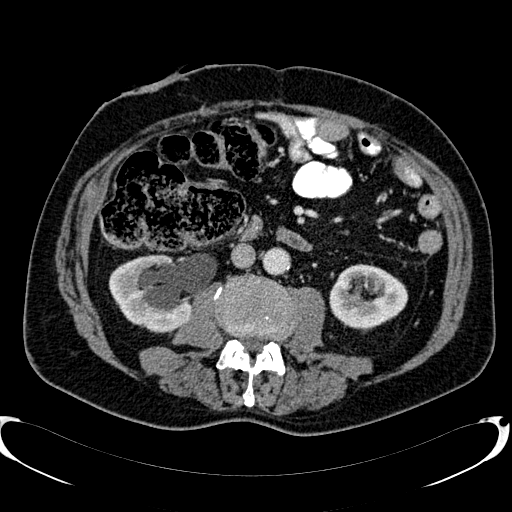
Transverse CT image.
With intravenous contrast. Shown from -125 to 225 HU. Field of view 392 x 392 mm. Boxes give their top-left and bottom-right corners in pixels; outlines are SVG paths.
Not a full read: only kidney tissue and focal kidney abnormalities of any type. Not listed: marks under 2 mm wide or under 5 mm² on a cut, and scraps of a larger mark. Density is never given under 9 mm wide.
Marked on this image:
Right kidney x1=108 y1=254 x2=193 y2=334; the slice crosses its mid portion. Left kidney tissue: x1=328 y1=263 x2=410 y2=331.
No focal lesion is recorded in either kidney on this cut.